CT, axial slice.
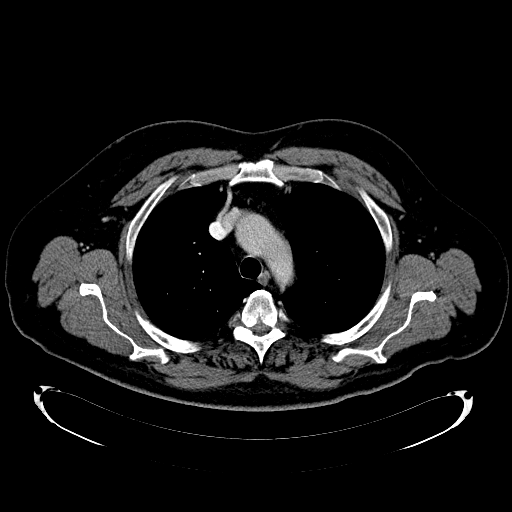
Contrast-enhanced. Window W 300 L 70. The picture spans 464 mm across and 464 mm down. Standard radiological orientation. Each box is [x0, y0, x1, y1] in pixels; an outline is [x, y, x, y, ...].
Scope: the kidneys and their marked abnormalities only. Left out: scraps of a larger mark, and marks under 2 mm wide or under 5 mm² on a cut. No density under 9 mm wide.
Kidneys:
No kidney is on this slice, which lies roughly 22 cm above the level of the kidneys.